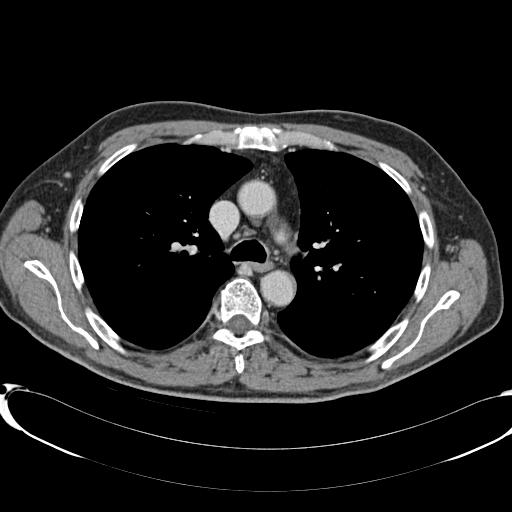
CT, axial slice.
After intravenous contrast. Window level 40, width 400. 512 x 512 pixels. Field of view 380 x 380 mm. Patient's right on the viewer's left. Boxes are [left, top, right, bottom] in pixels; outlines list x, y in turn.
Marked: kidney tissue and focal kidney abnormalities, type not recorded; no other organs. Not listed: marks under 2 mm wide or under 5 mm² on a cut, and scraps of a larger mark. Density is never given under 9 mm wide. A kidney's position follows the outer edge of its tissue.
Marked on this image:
The slice lies above the level of the kidney, by roughly 22 cm; no kidney tissue is cut.